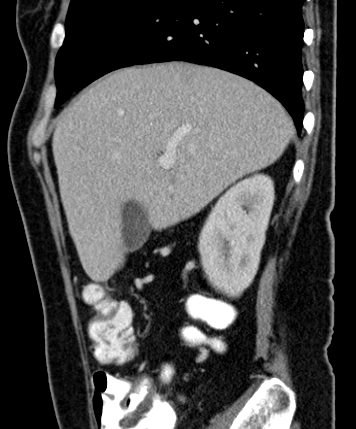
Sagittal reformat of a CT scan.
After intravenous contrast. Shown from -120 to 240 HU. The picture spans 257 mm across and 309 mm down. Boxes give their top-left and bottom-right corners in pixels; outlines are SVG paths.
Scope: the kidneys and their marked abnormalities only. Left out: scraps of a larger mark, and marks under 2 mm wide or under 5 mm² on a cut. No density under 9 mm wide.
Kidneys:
Right kidney tissue: x1=196 y1=172 x2=277 y2=299.
The right kidney shows no marked focal lesion here.